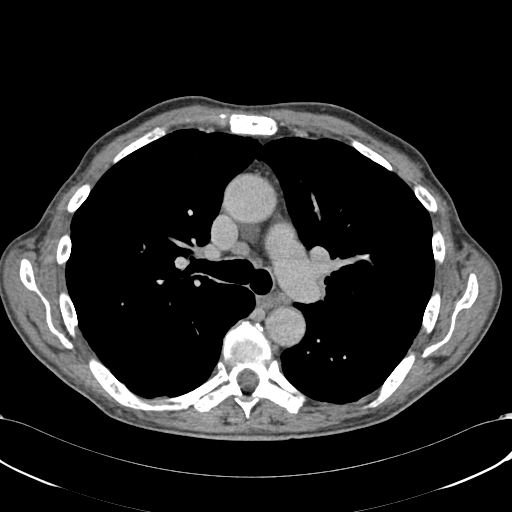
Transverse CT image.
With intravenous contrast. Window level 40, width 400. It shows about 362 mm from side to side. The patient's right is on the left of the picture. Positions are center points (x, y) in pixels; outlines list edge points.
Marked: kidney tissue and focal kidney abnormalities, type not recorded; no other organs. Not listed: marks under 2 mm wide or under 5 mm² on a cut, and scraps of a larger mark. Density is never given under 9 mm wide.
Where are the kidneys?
This slice is roughly 17 cm above the level of the kidneys and shows no kidney.
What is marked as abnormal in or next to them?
None.